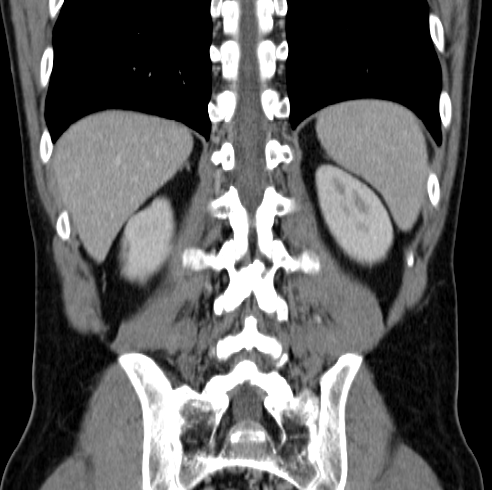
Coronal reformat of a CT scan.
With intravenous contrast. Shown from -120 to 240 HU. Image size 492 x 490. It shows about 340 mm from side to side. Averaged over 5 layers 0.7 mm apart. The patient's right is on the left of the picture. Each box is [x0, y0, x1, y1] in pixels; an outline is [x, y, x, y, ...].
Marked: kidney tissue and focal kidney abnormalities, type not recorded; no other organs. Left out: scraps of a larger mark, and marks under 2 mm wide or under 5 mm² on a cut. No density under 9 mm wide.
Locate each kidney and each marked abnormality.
Right kidney [122, 197, 175, 282]. Left kidney tissue: [314, 163, 395, 265].
No abnormality is recorded in either kidney on this cut.